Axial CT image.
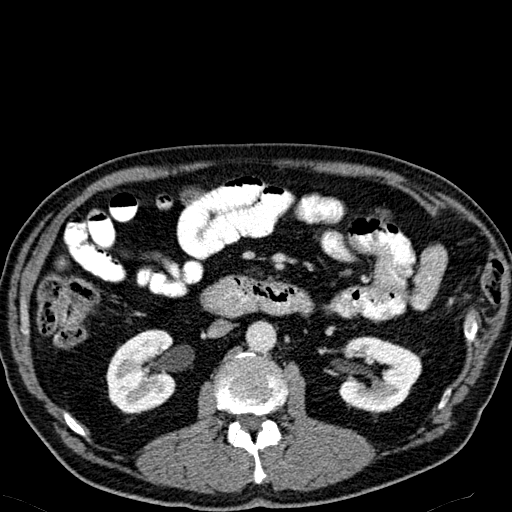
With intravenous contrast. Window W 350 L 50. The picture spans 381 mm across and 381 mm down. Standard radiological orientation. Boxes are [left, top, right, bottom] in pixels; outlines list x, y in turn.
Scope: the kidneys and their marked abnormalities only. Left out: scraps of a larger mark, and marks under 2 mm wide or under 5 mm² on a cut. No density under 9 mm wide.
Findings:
Right kidney [105, 328, 177, 415], at the level of its mid portion. The left renal parenchyma is at [338, 335, 424, 415]; the slice crosses its mid portion.
No focal lesion is recorded in the left kidney on this cut.